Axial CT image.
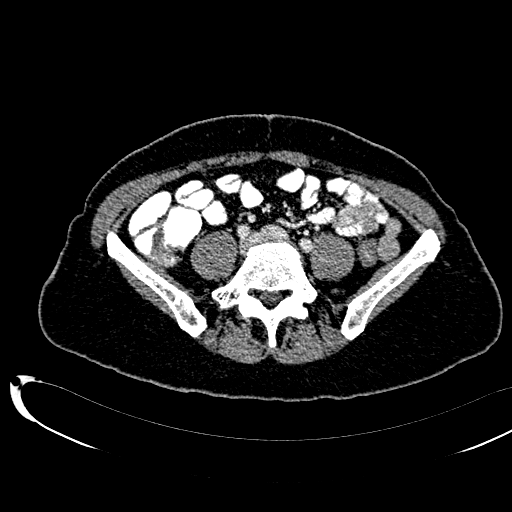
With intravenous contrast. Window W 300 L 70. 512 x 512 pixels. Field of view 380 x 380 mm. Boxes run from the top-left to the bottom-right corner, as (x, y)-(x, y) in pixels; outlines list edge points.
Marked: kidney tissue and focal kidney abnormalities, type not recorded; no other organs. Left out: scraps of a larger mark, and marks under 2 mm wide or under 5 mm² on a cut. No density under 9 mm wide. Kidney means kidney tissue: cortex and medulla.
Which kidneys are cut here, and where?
No kidney is on this slice, which lies roughly 4 cm below the level of the kidneys.
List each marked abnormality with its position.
None.